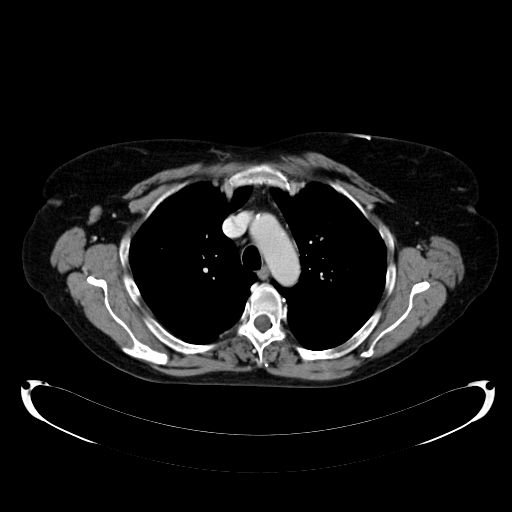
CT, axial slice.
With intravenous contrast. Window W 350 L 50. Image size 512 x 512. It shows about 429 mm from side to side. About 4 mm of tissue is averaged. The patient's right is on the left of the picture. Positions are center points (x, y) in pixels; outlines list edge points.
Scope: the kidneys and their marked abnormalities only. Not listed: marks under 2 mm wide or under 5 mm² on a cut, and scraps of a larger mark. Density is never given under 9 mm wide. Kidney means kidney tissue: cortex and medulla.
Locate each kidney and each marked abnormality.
The slice lies above the level of the kidney, by about 18 cm; no kidney tissue is cut.